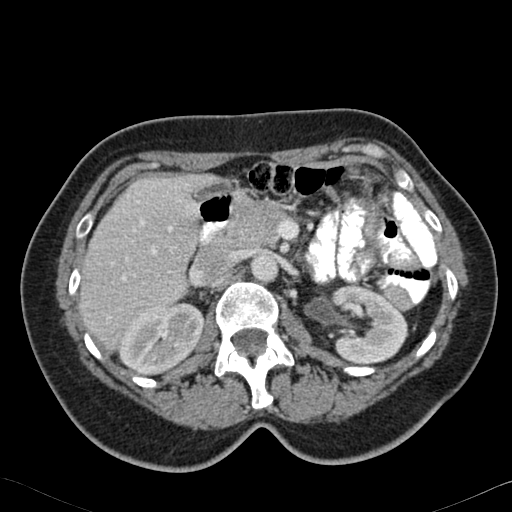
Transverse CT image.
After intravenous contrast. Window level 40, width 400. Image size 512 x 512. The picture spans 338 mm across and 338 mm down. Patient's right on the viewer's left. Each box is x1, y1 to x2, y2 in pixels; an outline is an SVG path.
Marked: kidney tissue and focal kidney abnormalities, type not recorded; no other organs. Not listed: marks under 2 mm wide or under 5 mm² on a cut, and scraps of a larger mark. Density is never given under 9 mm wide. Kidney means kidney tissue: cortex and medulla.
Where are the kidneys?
Right kidney tissue: outline M179 304H189L194 306L200 311L204 319L201 338L191 353L177 365L157 375H143L144 374L139 372V370L134 369L125 364L120 357L121 343L125 334L132 324L140 316L149 310L162 309L165 311L167 309L168 311L174 306H178Z, at the level of its upper pole. Left kidney tissue: outline M343 286H355L370 289L390 302L404 317L407 323L408 335L397 354L383 362L376 364L354 363L340 357L335 349L336 340L340 338L364 337L372 329L374 322L373 319L369 315L366 307L363 304H355L352 302L339 305L335 304L333 300V294L339 288H343Z; the slice crosses its mid portion.
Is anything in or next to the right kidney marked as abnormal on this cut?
No. The right kidney shows no marked focal abnormality here.
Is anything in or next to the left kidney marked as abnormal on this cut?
No. The left kidney shows no marked focal abnormality here.